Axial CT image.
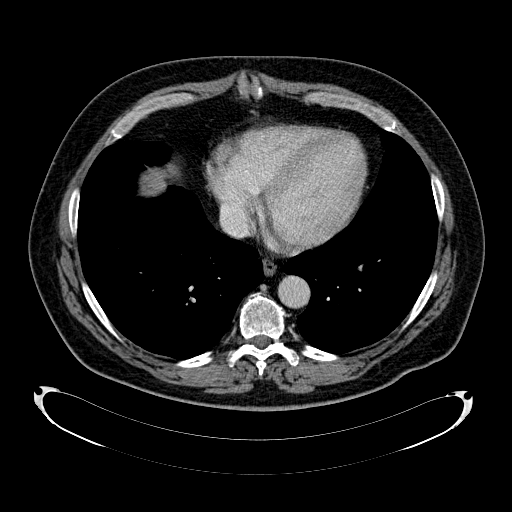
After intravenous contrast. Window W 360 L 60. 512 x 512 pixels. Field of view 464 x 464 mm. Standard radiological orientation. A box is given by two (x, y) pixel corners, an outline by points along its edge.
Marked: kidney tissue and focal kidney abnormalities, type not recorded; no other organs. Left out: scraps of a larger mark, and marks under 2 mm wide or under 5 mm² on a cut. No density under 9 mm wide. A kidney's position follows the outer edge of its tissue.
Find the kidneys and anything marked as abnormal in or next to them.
The slice lies above the level of the kidneys, by about 8 cm; no kidney tissue is cut.